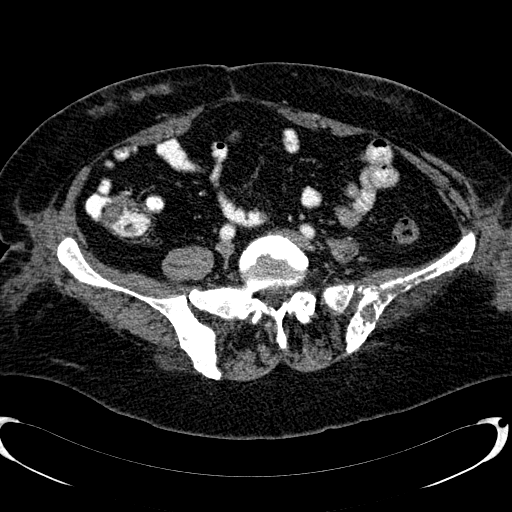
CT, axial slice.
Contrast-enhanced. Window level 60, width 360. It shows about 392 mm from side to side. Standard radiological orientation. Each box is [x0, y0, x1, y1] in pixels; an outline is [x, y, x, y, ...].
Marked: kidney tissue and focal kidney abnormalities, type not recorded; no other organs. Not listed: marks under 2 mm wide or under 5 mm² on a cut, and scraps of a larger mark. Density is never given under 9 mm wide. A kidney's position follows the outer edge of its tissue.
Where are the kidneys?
No kidney is on this slice, which lies roughly 7 cm below the level of the kidneys.
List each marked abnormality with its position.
None.